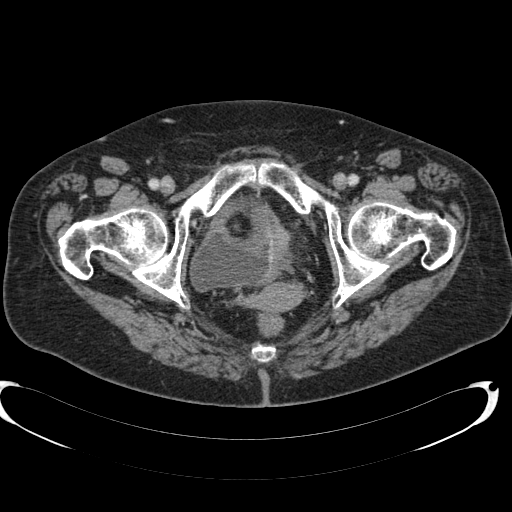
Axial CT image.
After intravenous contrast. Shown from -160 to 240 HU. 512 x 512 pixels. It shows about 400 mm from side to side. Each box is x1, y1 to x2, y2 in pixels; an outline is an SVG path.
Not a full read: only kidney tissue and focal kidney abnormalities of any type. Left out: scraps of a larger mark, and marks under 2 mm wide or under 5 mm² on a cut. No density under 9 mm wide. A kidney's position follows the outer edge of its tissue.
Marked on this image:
The slice lies below the level of the kidneys, by roughly 14 cm; no kidney tissue is cut.